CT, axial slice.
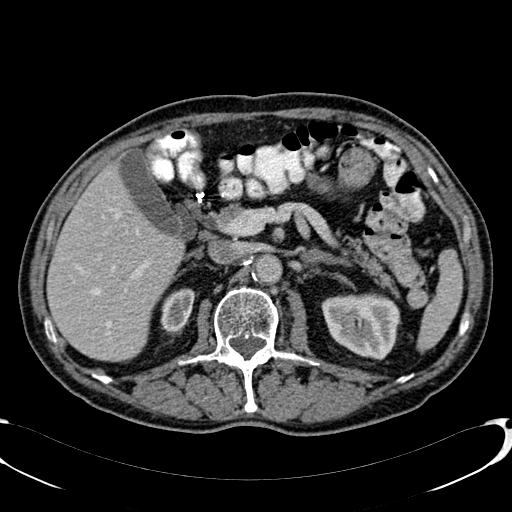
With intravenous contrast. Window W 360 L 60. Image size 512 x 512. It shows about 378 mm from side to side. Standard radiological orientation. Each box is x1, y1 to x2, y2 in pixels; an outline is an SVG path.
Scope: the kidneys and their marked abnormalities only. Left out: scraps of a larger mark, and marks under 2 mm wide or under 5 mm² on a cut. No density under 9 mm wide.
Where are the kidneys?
Right kidney x1=159 y1=287 x2=197 y2=334; the slice crosses its upper pole. Left kidney tissue: x1=320 y1=292 x2=402 y2=361, cut through its upper pole.
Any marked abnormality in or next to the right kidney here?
No. No lesion is recorded in the right kidney on this cut.
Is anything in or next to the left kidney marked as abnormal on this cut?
No. No lesion is recorded in the left kidney on this cut.